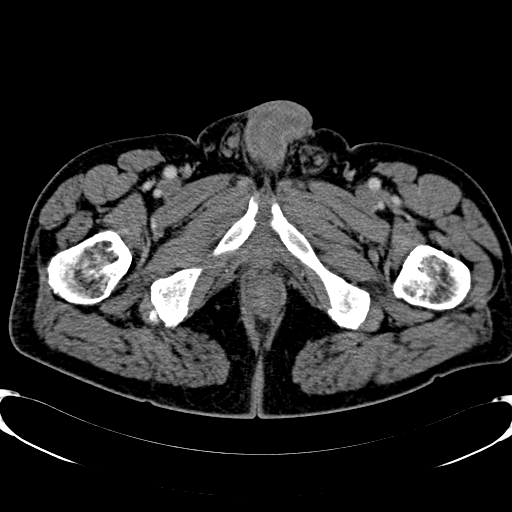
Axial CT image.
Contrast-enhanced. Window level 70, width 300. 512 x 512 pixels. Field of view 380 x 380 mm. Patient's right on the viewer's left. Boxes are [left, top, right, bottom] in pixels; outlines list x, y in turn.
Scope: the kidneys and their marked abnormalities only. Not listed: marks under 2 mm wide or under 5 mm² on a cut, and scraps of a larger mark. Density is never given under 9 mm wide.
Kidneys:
The slice lies below the level of the kidneys, by about 21 cm; no kidney tissue is cut.